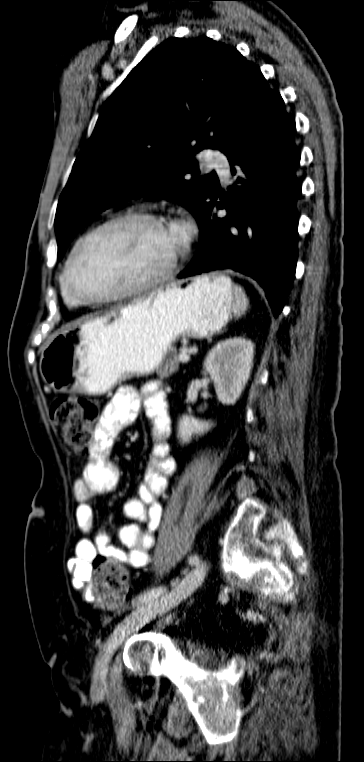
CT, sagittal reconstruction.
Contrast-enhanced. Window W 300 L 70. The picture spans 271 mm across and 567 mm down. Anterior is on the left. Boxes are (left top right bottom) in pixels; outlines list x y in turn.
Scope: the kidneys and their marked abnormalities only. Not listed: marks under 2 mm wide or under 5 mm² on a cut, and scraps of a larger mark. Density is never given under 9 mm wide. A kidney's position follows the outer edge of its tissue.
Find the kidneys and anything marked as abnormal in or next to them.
Left kidney tissue: in two parts, outline (183 414 187 414 190 416 198 418 203 422 206 421 211 426 206 433 198 434 193 436 188 442 182 442 179 439 179 423 180 418) and outline (230 337 245 337 250 339 250 341 254 344 254 352 253 361 251 364 250 377 240 397 234 404 224 405 218 397 214 381 206 372 203 366 205 359 217 343 221 341 226 341).
The left kidney shows no marked lesion here.